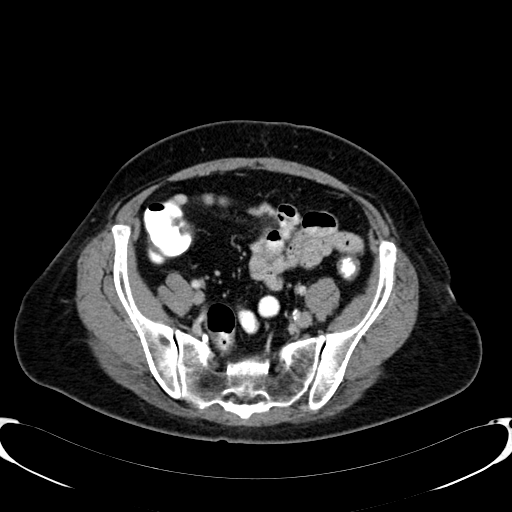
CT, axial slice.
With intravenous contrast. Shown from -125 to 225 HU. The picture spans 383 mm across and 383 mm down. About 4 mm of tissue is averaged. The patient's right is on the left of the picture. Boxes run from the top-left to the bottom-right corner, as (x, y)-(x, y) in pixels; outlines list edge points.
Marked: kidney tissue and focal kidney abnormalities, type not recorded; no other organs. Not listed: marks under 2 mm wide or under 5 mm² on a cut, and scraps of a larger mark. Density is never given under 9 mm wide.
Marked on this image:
This slice is about 8 cm below the level of the kidneys and shows no kidney.